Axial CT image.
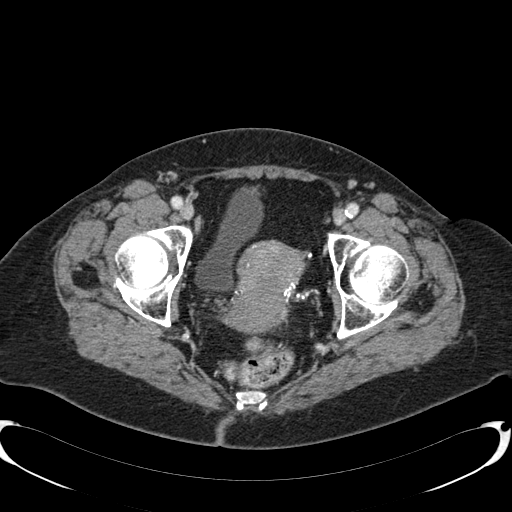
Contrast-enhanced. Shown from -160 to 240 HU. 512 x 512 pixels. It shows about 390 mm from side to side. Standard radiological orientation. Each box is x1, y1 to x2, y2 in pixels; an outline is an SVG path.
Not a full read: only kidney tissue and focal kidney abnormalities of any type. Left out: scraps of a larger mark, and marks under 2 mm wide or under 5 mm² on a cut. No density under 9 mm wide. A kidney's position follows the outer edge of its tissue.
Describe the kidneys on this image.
This slice is roughly 15 cm below the level of the kidney and shows no kidney.